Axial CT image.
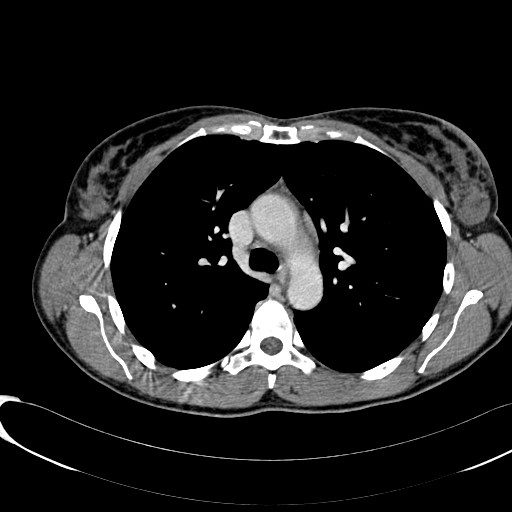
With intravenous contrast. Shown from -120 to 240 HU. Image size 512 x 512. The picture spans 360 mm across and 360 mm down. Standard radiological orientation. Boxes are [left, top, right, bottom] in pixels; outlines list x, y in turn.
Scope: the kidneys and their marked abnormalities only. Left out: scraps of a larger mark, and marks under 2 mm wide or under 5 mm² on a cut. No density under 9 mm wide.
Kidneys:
No kidney is on this slice, which lies roughly 15 cm above the level of the kidneys.